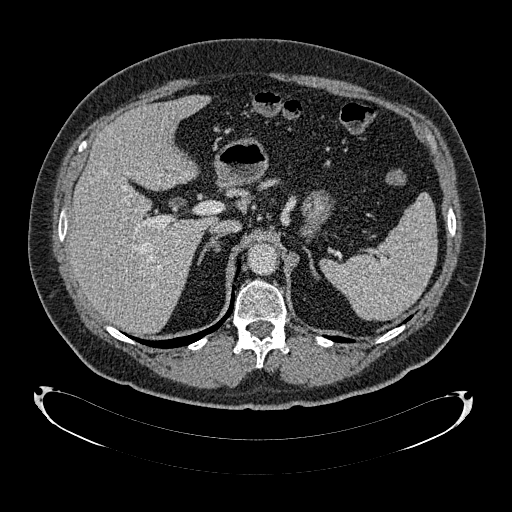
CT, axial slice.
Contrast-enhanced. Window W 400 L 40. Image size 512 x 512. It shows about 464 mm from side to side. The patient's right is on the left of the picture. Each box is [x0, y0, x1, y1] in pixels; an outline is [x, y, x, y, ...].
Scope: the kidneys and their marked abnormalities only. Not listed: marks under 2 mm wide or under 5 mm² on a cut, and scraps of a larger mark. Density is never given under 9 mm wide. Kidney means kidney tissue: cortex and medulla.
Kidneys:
No kidney is on this slice, which lies less than 3 cm above the level of the kidneys.